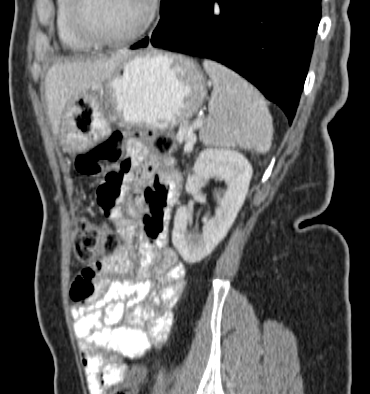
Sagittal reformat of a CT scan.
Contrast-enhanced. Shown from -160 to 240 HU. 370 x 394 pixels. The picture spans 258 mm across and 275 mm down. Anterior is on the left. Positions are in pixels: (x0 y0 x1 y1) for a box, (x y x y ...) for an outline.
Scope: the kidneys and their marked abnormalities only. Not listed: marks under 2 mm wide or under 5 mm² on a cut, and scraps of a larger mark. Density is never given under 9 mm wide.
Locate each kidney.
Left kidney tissue: outline (216 148 222 148 227 151 240 151 250 162 253 168 253 176 251 178 250 189 248 191 247 198 238 212 234 224 224 239 215 247 215 249 208 255 207 258 204 258 201 262 198 262 193 265 185 262 181 255 178 253 178 251 172 245 172 224 174 222 175 214 179 209 182 209 189 205 191 211 191 219 188 226 190 231 200 232 205 220 213 214 220 203 221 194 225 187 220 179 212 179 208 182 204 189 197 193 188 193 187 191 187 179 191 174 195 173 192 166 198 155 202 151 211 151).
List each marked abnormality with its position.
- Left renal focal lesion, at (188 169 196 175); under 5 mm on this cut.